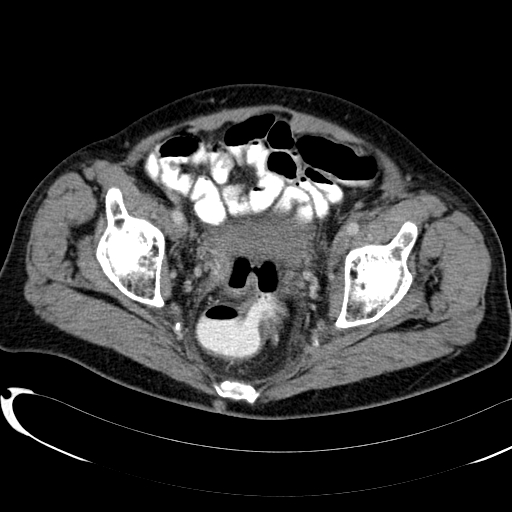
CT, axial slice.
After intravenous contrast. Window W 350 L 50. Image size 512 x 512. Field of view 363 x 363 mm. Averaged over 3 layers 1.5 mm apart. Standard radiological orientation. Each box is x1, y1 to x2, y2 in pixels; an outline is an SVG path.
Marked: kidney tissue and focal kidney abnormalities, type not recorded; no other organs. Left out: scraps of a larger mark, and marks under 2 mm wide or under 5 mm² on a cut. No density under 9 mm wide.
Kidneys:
This slice is roughly 10 cm below the level of the kidneys and shows no kidney.